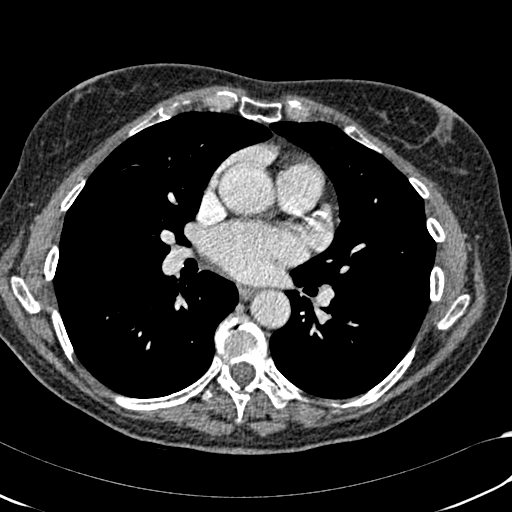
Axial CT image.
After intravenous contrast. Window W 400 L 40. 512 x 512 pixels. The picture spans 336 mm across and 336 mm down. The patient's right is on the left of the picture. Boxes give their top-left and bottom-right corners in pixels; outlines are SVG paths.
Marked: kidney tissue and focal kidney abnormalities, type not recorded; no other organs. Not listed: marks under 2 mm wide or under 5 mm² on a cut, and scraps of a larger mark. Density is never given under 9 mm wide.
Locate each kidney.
The slice lies above the level of the kidneys, by about 12 cm; no kidney tissue is cut.
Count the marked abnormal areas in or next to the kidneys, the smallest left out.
None.